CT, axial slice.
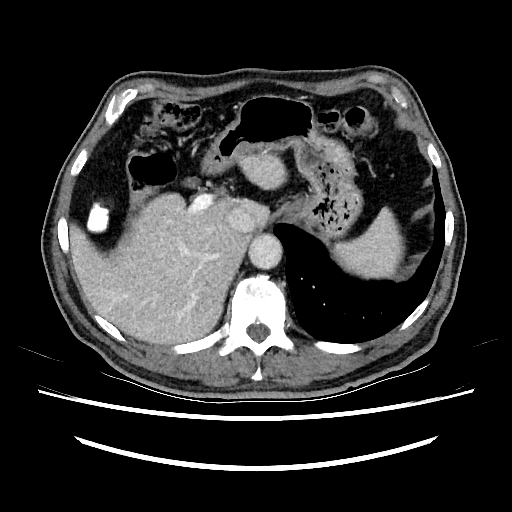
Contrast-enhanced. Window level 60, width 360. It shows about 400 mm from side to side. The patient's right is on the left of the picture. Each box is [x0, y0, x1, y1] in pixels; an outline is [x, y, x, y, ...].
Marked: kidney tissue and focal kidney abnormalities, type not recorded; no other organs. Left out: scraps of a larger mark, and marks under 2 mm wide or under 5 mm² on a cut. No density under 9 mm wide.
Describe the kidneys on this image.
This slice is less than 3 cm above the level of the kidneys and shows no kidney.